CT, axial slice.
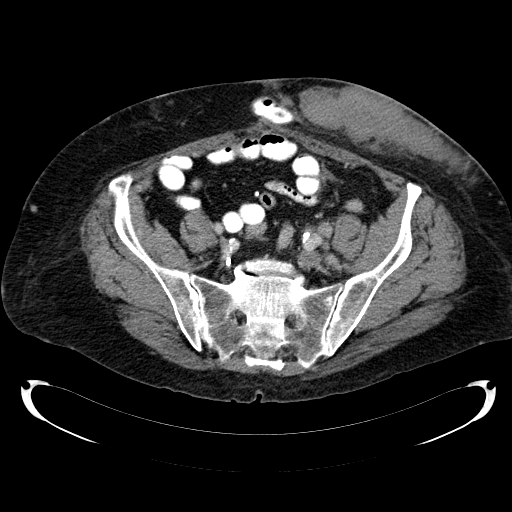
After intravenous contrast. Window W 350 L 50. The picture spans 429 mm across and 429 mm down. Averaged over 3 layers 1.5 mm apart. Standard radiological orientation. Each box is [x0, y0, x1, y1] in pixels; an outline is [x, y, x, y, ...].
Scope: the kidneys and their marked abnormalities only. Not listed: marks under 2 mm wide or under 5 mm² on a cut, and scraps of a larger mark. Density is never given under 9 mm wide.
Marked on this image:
This slice is about 9 cm below the level of the kidney and shows no kidney.